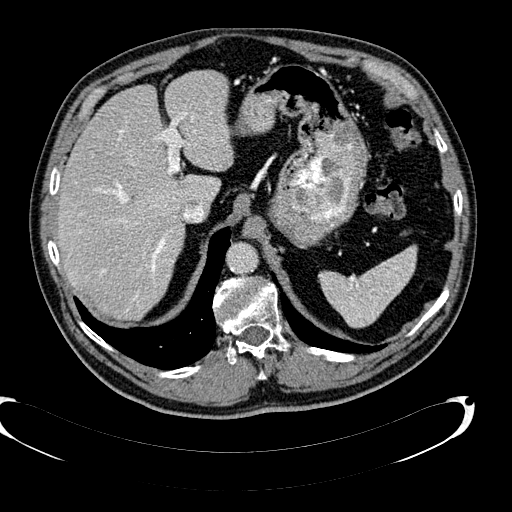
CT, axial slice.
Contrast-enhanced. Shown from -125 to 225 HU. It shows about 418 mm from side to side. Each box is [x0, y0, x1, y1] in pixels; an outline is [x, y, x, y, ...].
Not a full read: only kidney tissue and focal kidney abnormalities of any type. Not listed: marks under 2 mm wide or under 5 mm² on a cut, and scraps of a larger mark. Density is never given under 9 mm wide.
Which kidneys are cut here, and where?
No kidney is on this slice, which lies roughly 3 cm above the level of the kidneys.
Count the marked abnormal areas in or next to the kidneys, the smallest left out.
None.